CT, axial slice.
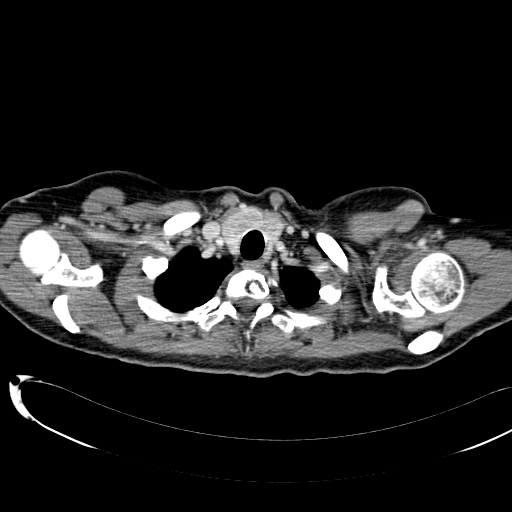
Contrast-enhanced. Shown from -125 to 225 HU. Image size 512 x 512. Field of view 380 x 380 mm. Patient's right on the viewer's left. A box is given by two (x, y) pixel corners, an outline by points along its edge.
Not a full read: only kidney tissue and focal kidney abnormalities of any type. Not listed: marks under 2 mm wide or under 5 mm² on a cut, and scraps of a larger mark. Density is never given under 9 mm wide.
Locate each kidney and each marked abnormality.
This slice is about 24 cm above the level of the kidneys and shows no kidney.